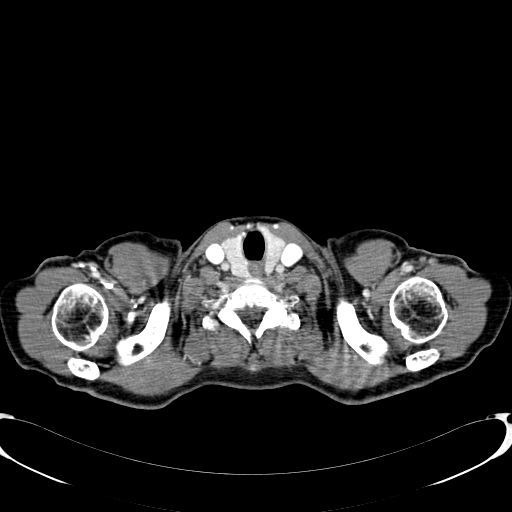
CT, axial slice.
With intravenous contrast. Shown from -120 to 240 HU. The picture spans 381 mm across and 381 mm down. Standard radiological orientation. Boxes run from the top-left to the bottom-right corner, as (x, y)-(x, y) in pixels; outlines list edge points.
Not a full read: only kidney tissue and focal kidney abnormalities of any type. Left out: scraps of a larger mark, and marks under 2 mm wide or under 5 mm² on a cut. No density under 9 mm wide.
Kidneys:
The slice lies above the level of the kidneys, by roughly 29 cm; no kidney tissue is cut.